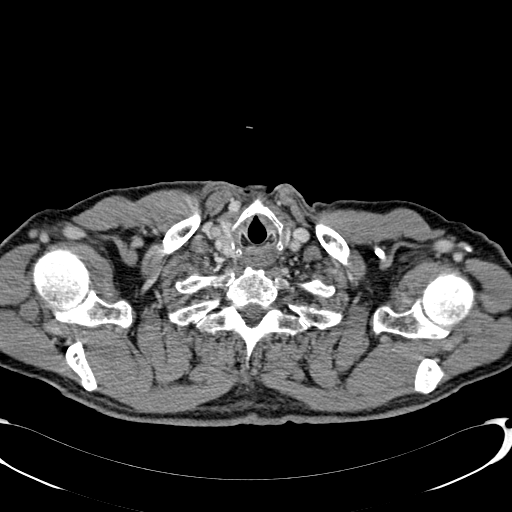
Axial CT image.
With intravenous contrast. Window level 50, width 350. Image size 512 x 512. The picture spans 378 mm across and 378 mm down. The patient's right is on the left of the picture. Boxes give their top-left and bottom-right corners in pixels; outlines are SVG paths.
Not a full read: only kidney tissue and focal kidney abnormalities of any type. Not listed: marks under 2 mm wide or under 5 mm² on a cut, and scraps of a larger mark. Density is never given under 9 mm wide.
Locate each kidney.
The slice lies above the level of the kidneys, by roughly 31 cm; no kidney tissue is cut.
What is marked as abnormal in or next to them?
None.